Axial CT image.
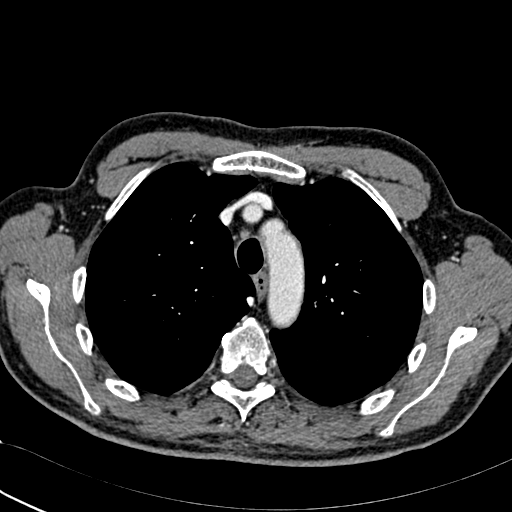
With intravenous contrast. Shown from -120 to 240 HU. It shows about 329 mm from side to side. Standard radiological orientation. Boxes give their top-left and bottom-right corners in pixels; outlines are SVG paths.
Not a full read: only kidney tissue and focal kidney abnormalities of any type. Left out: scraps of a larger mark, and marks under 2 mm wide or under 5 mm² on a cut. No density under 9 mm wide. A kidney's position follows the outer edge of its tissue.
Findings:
The slice lies above the level of the kidney, by about 21 cm; no kidney tissue is cut.